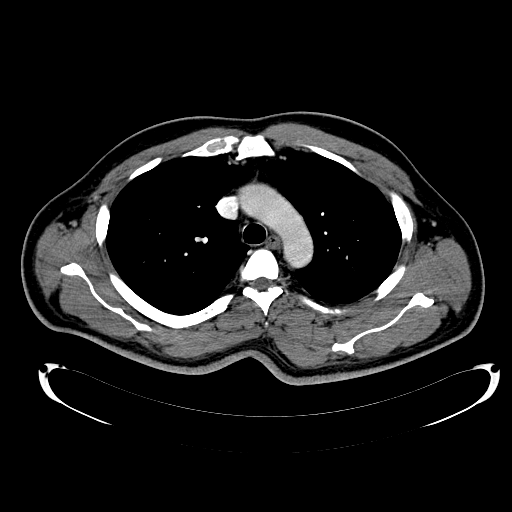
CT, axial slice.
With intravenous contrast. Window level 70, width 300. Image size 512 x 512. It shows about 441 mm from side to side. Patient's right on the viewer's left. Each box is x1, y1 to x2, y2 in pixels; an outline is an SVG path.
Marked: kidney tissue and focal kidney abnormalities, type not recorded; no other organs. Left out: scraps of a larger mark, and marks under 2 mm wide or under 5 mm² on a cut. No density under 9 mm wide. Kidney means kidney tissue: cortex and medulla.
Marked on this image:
The slice lies above the level of the kidneys, by about 18 cm; no kidney tissue is cut.